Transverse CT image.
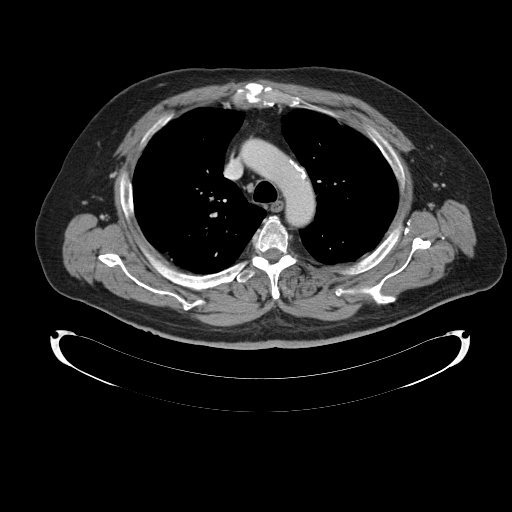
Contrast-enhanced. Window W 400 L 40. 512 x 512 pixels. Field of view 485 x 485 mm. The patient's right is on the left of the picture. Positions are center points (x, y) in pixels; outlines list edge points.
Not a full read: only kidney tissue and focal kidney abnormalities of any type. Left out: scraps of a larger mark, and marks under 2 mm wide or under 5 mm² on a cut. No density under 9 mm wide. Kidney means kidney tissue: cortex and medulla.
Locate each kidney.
No kidney is on this slice, which lies about 20 cm above the level of the kidneys.
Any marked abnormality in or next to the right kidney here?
No.
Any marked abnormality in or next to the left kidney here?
No.